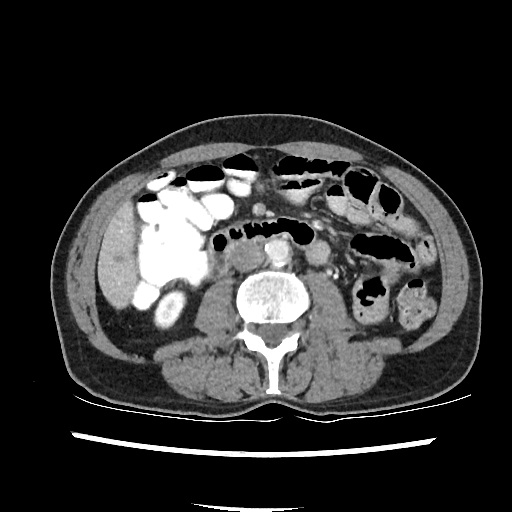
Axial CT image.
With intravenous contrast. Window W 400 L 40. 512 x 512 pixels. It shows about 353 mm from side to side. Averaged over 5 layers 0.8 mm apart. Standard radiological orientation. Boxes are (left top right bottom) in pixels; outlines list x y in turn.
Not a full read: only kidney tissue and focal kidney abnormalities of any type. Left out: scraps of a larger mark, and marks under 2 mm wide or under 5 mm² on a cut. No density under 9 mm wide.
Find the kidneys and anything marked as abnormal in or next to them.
The right renal parenchyma is at (153 288 188 330), at the level of its lower third. No left kidney on this image.
No focal abnormality is marked in the right kidney on this image.